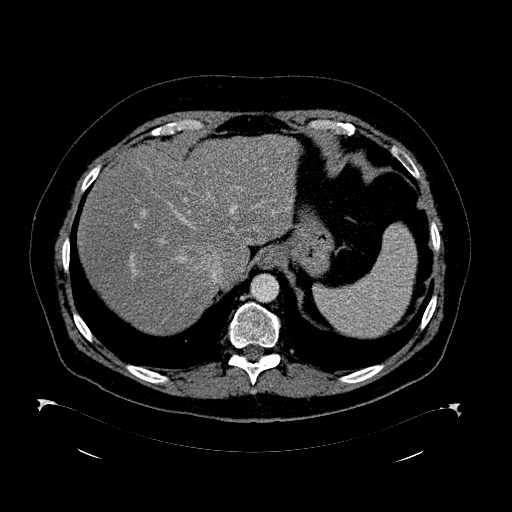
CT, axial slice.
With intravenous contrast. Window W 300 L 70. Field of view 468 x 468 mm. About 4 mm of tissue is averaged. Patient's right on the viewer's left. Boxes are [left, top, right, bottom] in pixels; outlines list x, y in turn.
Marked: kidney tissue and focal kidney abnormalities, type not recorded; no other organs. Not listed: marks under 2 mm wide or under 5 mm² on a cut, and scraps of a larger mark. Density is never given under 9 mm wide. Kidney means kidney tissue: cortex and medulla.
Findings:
No kidney is on this slice, which lies about 4 cm above the level of the kidneys.